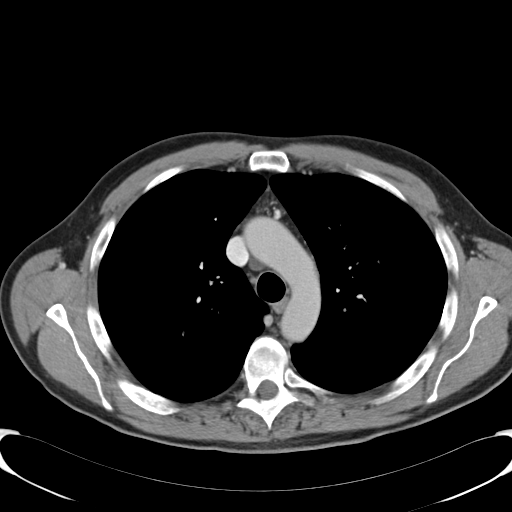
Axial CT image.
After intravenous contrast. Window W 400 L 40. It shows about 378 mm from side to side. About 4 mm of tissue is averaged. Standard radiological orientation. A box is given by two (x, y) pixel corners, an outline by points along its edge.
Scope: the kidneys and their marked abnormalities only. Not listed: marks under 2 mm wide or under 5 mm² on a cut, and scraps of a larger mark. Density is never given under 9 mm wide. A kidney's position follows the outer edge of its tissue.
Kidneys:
This slice is about 21 cm above the level of the kidney and shows no kidney.